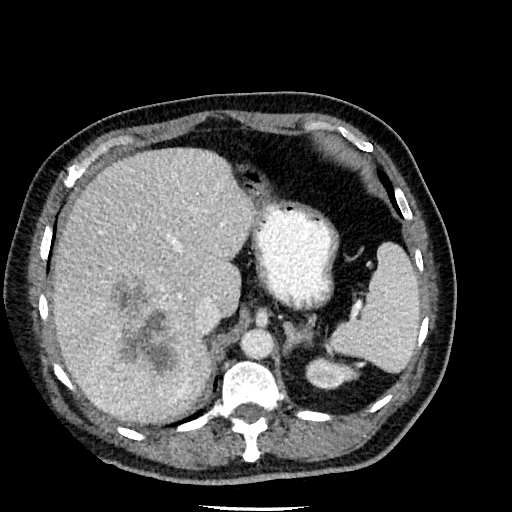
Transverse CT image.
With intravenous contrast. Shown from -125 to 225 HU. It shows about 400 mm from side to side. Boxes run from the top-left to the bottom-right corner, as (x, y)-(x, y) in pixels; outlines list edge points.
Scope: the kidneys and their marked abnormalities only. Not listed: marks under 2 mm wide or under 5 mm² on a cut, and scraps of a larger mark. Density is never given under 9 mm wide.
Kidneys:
No right kidney on this image. Left kidney tissue: (305, 358)-(356, 390), cut through its upper pole.
No abnormality is recorded in the left kidney on this cut.